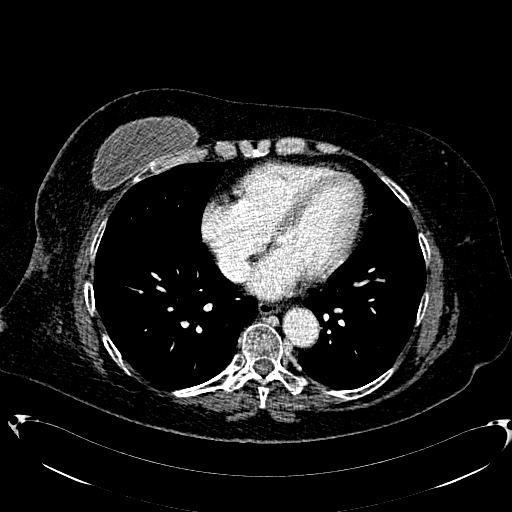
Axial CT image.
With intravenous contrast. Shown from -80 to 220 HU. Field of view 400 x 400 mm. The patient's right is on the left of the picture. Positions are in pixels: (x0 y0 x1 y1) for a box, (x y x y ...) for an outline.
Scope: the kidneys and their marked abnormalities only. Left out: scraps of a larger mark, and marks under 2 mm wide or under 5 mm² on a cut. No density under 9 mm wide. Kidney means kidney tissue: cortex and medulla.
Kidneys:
No kidney is on this slice, which lies about 10 cm above the level of the kidneys.